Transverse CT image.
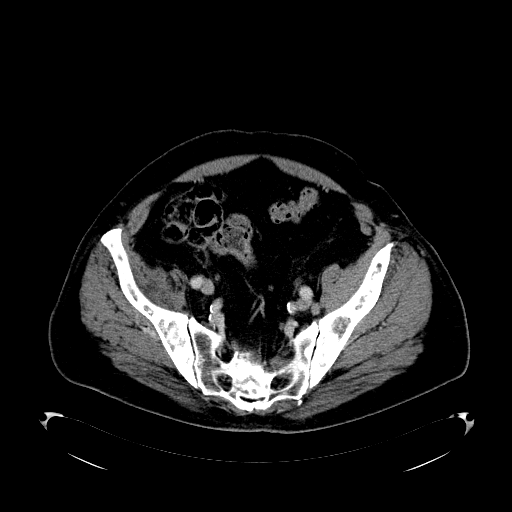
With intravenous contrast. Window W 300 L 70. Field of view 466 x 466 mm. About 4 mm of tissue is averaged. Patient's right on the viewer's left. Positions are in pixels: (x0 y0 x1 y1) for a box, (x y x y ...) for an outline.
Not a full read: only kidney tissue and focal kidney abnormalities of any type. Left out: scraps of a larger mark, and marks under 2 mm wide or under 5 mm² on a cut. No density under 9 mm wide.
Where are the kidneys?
The slice lies below the level of the kidneys, by roughly 13 cm; no kidney tissue is cut.
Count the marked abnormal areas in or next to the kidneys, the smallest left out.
None.